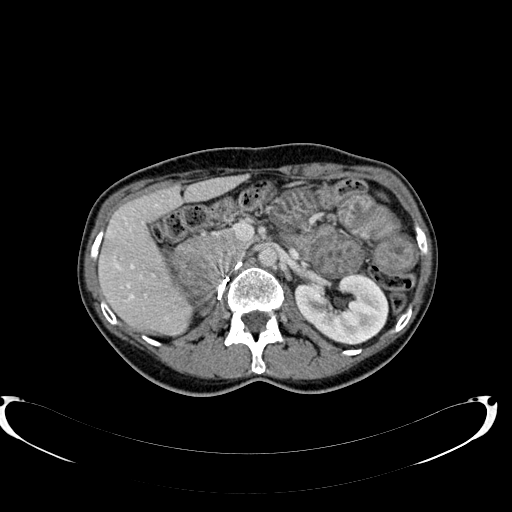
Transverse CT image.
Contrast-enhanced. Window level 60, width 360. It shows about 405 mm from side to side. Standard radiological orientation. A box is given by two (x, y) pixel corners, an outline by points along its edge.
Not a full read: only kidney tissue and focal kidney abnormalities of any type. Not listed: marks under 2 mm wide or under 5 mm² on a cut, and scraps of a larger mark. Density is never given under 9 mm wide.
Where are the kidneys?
The right kidney is absent. Left kidney tissue: outline (351, 275) (363, 276) (373, 281) (382, 290) (388, 304) (388, 312) (384, 326) (374, 336) (365, 342) (357, 344) (343, 343) (338, 340) (330, 338) (320, 331) (303, 316) (298, 306) (296, 298) (296, 291) (300, 286) (311, 286) (320, 291) (320, 294) (326, 300) (326, 303) (337, 312) (341, 312) (343, 314) (345, 312) (349, 312) (351, 310) (351, 304) (357, 298) (357, 297) (351, 293) (343, 294) (339, 289) (342, 279); the slice crosses its middle third.
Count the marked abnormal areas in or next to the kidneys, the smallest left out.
None.
No abnormality is recorded in the left kidney on this cut.